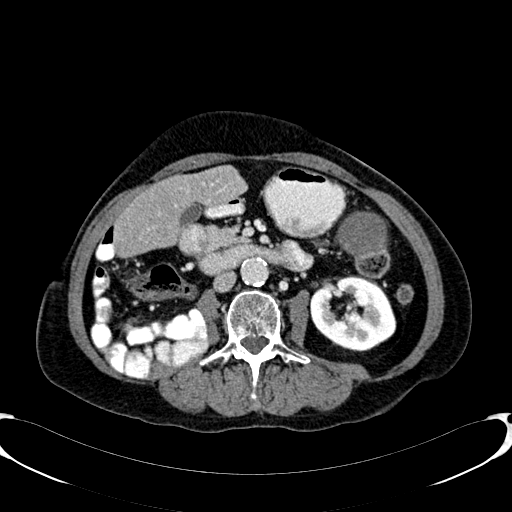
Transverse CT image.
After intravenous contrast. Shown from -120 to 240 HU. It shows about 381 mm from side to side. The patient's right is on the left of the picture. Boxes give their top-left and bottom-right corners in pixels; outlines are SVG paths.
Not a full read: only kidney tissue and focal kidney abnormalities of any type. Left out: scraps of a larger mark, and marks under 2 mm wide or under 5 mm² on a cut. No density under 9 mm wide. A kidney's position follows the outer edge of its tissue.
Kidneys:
The right kidney is absent. Left kidney tissue: x1=309 y1=275 x2=397 y2=353.
The left kidney shows no marked lesion here.